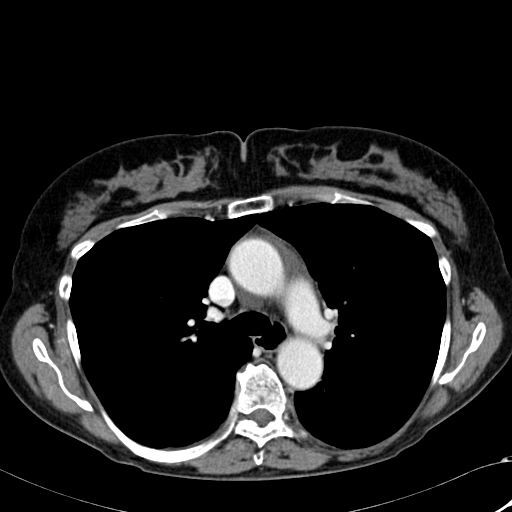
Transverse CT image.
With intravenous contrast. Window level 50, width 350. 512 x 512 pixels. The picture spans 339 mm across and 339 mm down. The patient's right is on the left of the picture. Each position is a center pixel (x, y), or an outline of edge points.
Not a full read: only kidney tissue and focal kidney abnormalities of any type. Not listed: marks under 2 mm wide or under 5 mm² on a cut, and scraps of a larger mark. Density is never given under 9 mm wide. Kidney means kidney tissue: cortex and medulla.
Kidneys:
No kidney is on this slice, which lies roughly 16 cm above the level of the kidney.